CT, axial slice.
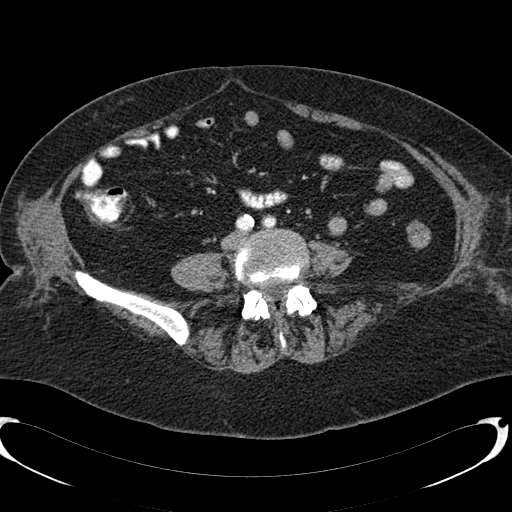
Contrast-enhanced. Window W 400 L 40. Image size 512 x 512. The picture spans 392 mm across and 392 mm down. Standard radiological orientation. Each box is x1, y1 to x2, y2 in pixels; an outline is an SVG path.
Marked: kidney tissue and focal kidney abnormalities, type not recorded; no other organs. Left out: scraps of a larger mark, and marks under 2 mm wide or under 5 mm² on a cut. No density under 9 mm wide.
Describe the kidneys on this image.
The slice lies below the level of the kidneys, by roughly 4 cm; no kidney tissue is cut.